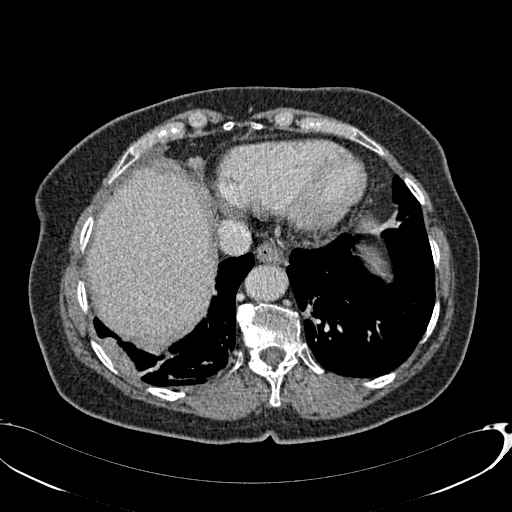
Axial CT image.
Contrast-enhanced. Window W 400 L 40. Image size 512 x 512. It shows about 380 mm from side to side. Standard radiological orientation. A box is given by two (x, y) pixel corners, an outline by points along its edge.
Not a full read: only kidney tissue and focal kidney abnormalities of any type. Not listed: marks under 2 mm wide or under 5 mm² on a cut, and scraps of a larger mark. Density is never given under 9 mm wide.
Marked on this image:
No kidney is on this slice, which lies about 6 cm above the level of the kidneys.